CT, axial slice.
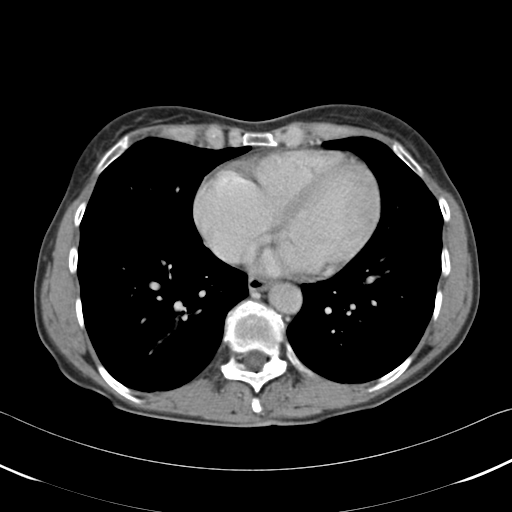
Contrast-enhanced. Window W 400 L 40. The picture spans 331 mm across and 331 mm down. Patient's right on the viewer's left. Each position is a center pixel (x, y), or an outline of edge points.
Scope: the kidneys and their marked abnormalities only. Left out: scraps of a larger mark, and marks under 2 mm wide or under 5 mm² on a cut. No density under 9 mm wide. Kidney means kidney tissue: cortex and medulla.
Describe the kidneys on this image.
No kidney is on this slice, which lies about 8 cm above the level of the kidneys.